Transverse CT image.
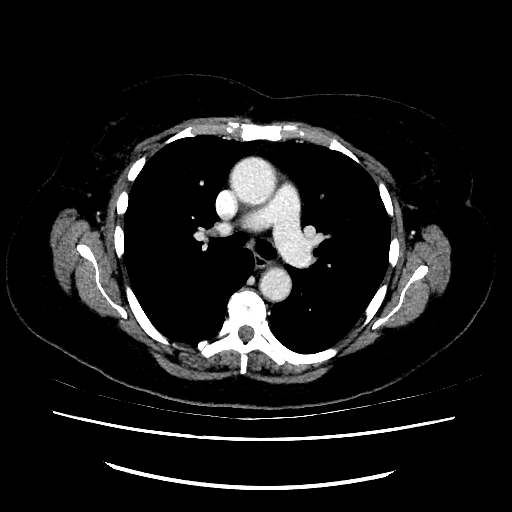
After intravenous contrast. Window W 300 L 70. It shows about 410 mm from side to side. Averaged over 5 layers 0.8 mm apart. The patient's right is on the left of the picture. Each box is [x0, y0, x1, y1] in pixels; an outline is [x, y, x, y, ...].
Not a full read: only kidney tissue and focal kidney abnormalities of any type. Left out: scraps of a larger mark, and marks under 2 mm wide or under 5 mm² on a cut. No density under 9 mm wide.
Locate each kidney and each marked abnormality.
No kidney is on this slice, which lies about 15 cm above the level of the kidneys.